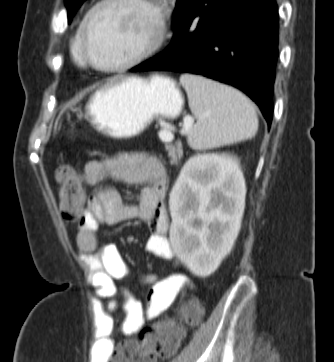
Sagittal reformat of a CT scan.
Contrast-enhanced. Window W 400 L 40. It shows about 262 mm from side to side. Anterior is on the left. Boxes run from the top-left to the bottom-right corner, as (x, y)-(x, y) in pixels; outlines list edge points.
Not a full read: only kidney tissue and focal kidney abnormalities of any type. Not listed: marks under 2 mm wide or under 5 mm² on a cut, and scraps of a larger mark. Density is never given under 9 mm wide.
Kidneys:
Left kidney tissue: outline (201, 153) (230, 153) (237, 157) (240, 161) (246, 183) (244, 214) (242, 216) (240, 231) (237, 235) (236, 241) (231, 252) (224, 258) (224, 260) (217, 270) (210, 276) (203, 278) (194, 275) (176, 257) (169, 238) (171, 225) (169, 196) (171, 190) (185, 163) (191, 157).
No focal abnormality is marked in the left kidney on this image.